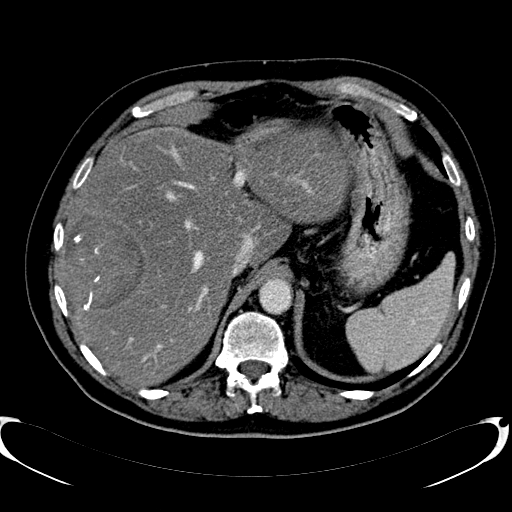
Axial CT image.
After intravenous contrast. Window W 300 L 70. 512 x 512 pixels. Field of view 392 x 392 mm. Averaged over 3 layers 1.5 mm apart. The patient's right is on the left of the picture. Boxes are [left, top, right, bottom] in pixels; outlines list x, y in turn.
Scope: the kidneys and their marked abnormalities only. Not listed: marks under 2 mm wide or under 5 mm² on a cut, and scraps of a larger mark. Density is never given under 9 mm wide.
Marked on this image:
No kidney is on this slice, which lies less than 3 cm above the level of the kidneys.